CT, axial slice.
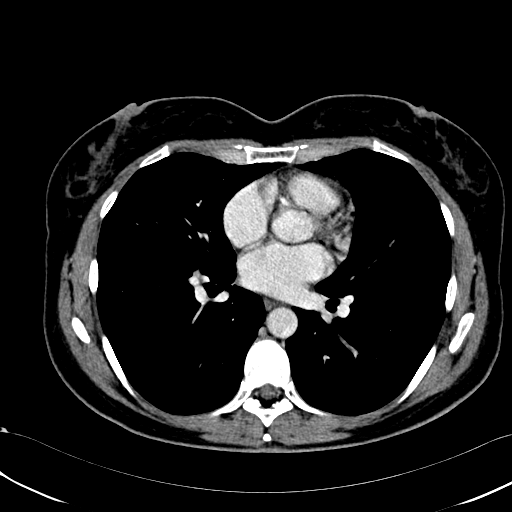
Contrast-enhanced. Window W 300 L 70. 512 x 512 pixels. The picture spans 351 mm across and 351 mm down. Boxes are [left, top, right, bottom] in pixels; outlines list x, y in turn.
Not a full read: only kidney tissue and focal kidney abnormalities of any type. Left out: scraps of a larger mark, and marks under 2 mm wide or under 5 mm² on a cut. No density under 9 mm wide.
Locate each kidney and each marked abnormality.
This slice is roughly 10 cm above the level of the kidneys and shows no kidney.